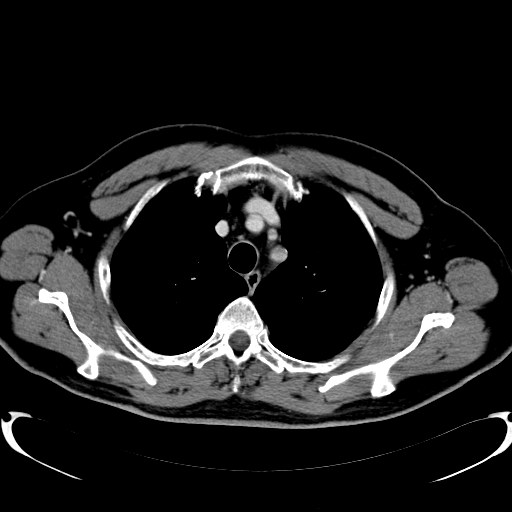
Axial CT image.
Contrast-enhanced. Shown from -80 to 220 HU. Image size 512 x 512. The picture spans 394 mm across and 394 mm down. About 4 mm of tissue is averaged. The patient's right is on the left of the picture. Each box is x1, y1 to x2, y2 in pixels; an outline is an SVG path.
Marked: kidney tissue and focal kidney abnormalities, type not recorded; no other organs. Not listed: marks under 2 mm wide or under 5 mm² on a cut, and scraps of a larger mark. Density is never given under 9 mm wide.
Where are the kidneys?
No kidney is on this slice, which lies about 21 cm above the level of the kidneys.
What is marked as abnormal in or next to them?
None.